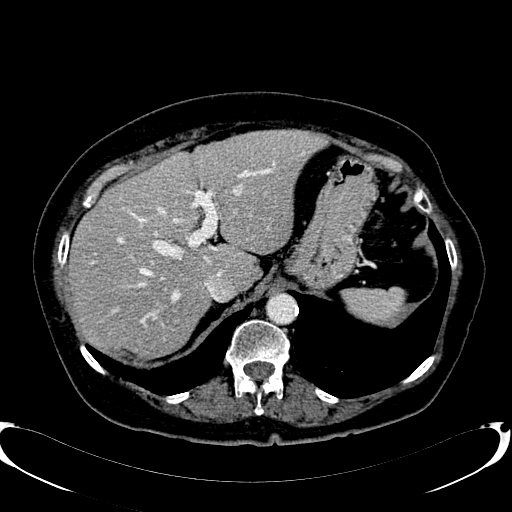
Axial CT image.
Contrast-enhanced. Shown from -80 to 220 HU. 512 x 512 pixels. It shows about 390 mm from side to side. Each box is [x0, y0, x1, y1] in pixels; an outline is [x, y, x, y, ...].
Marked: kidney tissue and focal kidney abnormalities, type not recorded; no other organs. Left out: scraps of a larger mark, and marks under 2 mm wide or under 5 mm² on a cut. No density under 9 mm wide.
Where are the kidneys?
The slice lies above the level of the kidney, by less than 3 cm; no kidney tissue is cut.
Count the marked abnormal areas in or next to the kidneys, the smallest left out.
None.